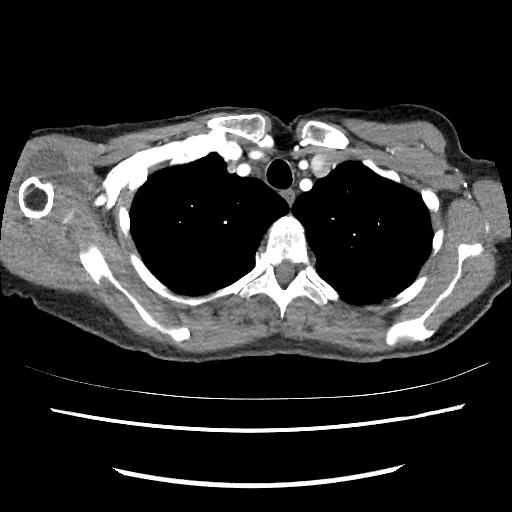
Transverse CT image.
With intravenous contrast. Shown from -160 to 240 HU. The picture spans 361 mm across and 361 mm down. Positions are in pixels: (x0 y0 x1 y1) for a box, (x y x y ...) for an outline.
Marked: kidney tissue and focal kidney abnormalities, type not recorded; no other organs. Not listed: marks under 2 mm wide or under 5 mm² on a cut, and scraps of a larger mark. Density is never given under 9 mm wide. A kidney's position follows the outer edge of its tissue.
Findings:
This slice is about 19 cm above the level of the kidneys and shows no kidney.